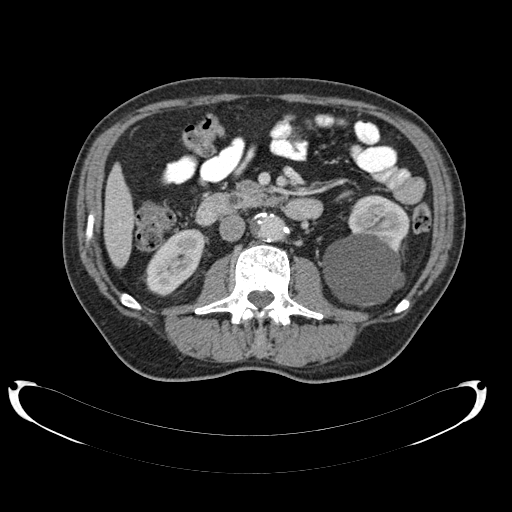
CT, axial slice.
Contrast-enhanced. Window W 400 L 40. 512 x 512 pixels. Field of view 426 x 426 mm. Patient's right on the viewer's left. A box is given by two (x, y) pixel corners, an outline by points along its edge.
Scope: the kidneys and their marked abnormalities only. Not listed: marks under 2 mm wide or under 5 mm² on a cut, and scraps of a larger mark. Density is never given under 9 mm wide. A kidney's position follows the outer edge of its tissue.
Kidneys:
The right renal parenchyma is at (144, 227)-(207, 298); the slice crosses its lower pole. Left kidney tissue: outline (368, 196) (379, 196) (385, 198) (388, 201) (397, 205) (408, 218) (409, 226) (406, 234) (400, 241) (399, 253) (384, 239) (375, 233) (353, 234) (351, 230) (351, 225) (349, 223) (351, 211) (354, 205) (361, 200) (360, 198).
72 mm focal abnormality of the left kidney, outline (356, 233) (376, 233) (385, 239) (398, 253) (401, 261) (401, 270) (406, 278) (404, 287) (402, 289) (396, 290) (383, 303) (366, 308) (353, 306) (342, 302) (334, 294) (328, 283) (324, 279) (324, 274) (321, 268) (321, 262) (325, 252) (332, 243); average density 5 HU, close to water in density.
The right kidney shows no marked focal abnormality here.